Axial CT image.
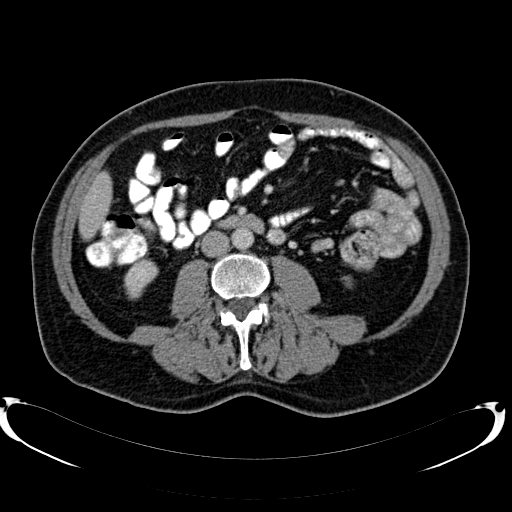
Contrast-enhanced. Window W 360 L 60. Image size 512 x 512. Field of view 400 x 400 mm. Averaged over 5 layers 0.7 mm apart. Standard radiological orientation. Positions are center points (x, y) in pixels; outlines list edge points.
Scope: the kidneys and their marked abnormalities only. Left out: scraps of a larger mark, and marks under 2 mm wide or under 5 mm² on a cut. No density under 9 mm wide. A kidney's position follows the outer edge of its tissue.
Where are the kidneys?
Right kidney tissue: outline (142, 260) (151, 261) (157, 268) (157, 275) (155, 277) (155, 279) (147, 286) (145, 291) (142, 293) (141, 296) (133, 298) (129, 296) (127, 289) (125, 288) (125, 275) (127, 274) (129, 269) (133, 265) (135, 265) (137, 262), at the level of its lower third. Left kidney center (348, 282).
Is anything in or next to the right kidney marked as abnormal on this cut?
No. No focal lesion is recorded in the right kidney on this cut.
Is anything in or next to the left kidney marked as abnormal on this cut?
No. No focal abnormality is marked in the left kidney on this image.